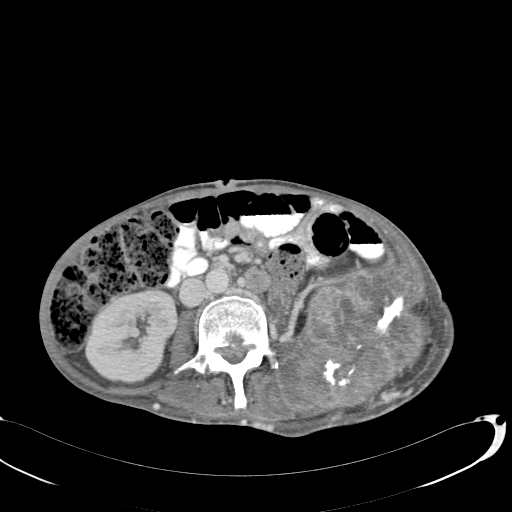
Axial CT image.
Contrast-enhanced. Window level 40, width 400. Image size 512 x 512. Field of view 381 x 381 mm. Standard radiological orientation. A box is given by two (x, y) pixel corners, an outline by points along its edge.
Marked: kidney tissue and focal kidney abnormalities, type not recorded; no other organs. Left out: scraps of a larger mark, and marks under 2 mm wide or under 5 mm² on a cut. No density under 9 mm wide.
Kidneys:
Right kidney tissue: (84, 288)-(179, 384). There is no left kidney.
No focal abnormality is marked in the right kidney on this image.